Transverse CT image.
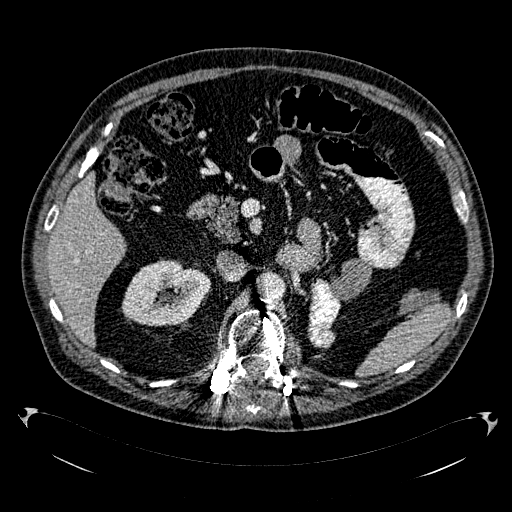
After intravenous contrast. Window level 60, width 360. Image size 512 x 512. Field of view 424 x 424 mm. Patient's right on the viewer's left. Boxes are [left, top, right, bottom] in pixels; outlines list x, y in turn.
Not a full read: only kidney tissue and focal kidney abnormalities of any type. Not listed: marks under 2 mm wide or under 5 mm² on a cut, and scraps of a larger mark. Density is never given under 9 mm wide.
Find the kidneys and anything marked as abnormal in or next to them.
The right renal parenchyma is at [121, 259, 212, 328]. The left kidney is absent.
No abnormality is recorded in the right kidney on this cut.